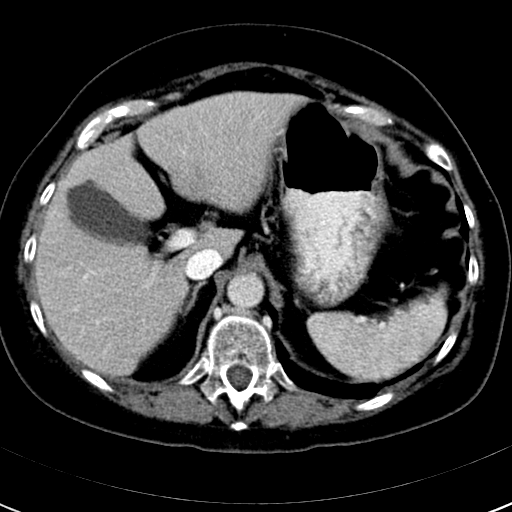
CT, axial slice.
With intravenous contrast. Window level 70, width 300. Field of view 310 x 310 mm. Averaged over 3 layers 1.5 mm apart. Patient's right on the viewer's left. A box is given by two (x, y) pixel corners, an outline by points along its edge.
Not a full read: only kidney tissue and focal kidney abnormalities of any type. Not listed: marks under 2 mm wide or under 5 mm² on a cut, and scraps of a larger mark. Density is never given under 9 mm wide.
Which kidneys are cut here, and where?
No kidney is on this slice, which lies less than 3 cm above the level of the kidneys.
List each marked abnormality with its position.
None.